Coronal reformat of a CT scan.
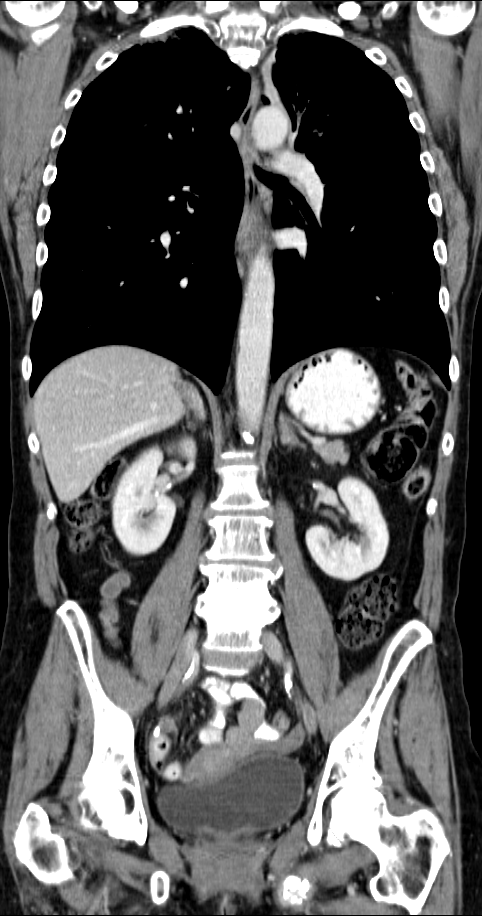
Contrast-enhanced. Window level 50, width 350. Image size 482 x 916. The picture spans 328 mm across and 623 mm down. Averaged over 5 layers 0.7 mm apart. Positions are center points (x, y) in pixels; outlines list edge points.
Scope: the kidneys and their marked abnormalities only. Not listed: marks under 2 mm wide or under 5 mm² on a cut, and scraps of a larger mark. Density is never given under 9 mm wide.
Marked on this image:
Right kidney tissue: in two parts, outline (151, 448) (160, 448) (163, 455) (162, 462) (158, 469) (155, 489) (158, 493) (167, 495) (175, 503) (175, 517) (171, 529) (158, 549) (155, 552) (151, 552) (149, 554) (136, 555) (130, 553) (118, 540) (114, 527) (112, 504) (118, 491) (119, 484) (124, 472) (135, 460) and outline (182, 439) (189, 439) (195, 445) (197, 449) (194, 457) (186, 457) (182, 454) (182, 447) (181, 446) (181, 440). Left kidney tissue: outline (346, 477) (357, 477) (366, 483) (370, 488) (386, 520) (389, 537) (387, 551) (379, 567) (364, 574) (356, 580) (341, 580) (329, 576) (319, 566) (316, 559) (306, 545) (306, 533) (312, 526) (327, 527) (331, 532) (337, 535) (337, 537) (340, 540) (343, 537) (348, 537) (354, 542) (362, 536) (359, 529) (352, 522) (351, 513) (347, 510) (343, 500) (339, 495) (339, 482).
No abnormality is recorded in either kidney on this cut.